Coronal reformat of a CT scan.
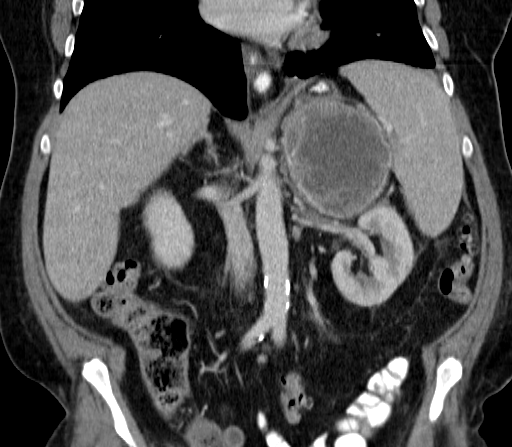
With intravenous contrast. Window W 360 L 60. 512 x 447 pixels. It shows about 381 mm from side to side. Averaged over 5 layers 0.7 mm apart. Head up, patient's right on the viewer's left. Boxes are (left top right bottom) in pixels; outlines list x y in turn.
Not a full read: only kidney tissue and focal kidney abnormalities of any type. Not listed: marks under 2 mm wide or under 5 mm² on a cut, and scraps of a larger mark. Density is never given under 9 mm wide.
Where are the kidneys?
Right kidney tissue: outline (159 193 163 195 169 195 179 205 185 218 191 226 194 234 194 246 190 257 187 262 178 269 170 269 166 267 156 257 152 237 145 224 145 209 150 200). Left kidney tissue: outline (379 207 393 208 406 226 413 244 414 266 404 282 387 302 384 303 382 306 374 306 370 308 365 306 357 306 349 302 341 294 333 277 332 262 339 250 349 250 355 258 351 267 351 271 355 277 361 282 369 282 372 279 373 276 370 268 370 260 372 258 382 256 387 248 387 245 378 234 370 234 361 228 359 225 359 218 363 214).
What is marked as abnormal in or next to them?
Mass next to the left kidney, 93 by 75 mm, outline (317 101 331 101 343 103 360 109 362 111 366 111 380 126 388 147 384 181 369 206 360 214 356 214 352 220 333 220 330 216 320 214 314 206 301 196 298 185 292 177 287 165 288 160 285 154 285 125 293 111 302 105); more likely adrenal than renal; about 30 HU inside, lower than the kidney tissue beside it (about 120 HU).
The right kidney shows no marked lesion here.